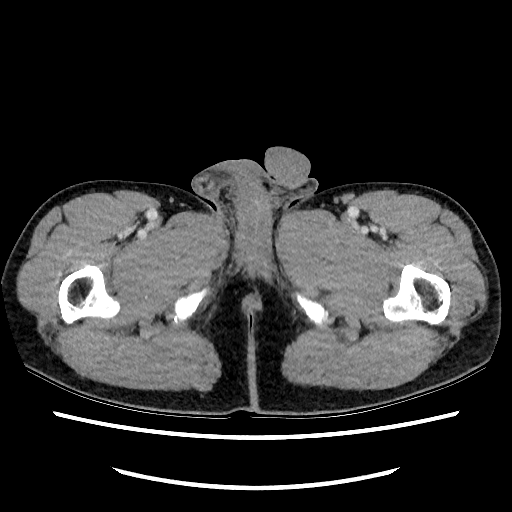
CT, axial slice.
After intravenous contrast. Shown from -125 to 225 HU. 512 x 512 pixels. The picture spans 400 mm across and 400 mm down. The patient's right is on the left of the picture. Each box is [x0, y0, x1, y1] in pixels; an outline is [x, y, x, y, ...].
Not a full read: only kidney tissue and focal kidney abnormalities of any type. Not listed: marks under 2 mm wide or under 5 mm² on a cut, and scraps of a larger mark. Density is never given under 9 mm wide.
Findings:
No kidney is on this slice, which lies roughly 27 cm below the level of the kidneys.